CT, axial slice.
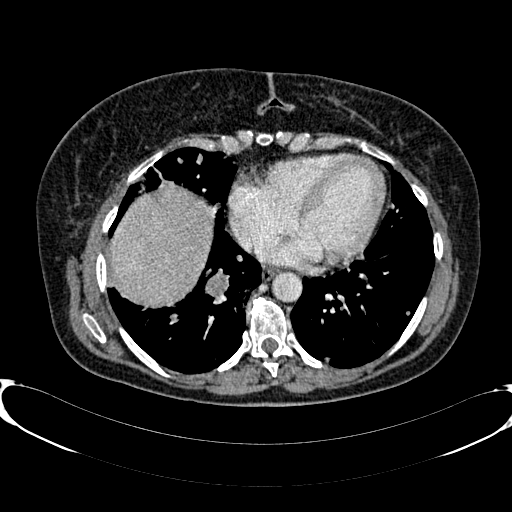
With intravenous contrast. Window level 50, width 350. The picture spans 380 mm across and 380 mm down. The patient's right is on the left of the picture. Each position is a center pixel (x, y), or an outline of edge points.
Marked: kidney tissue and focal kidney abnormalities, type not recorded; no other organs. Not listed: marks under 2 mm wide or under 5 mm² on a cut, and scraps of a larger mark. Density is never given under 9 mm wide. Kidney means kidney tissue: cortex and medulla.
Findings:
The slice lies above the level of the kidneys, by about 6 cm; no kidney tissue is cut.